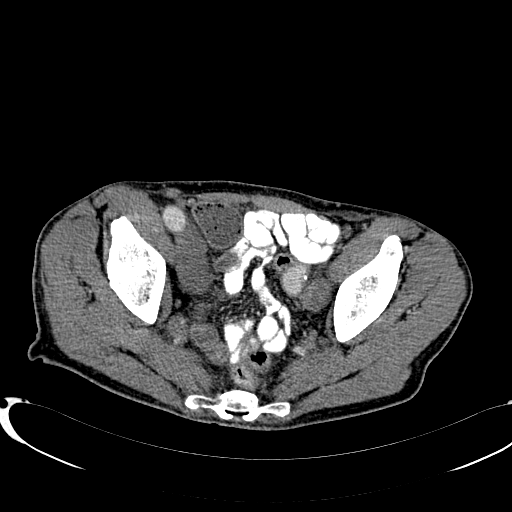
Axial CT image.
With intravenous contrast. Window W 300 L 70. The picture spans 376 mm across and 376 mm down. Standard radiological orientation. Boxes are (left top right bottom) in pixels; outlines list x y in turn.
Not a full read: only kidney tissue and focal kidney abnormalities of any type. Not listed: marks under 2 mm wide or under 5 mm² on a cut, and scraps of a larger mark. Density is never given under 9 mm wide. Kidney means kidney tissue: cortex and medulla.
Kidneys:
This slice is about 15 cm below the level of the kidneys and shows no kidney.